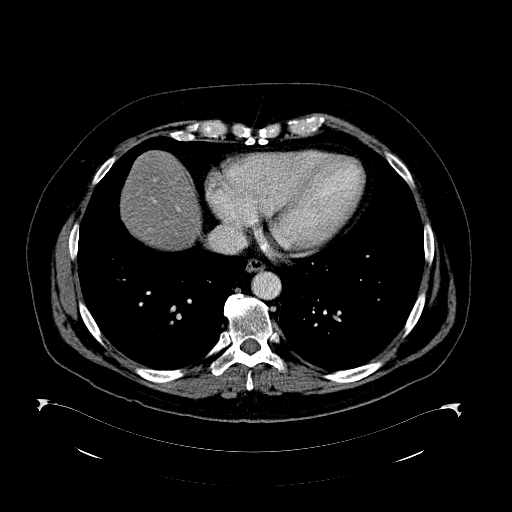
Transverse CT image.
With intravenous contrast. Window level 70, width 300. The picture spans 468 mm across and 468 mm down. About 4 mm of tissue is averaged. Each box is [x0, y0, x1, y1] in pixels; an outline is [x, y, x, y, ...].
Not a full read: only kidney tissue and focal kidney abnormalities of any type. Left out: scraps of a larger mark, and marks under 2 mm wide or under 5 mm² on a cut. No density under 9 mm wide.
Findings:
The slice lies above the level of the kidneys, by about 8 cm; no kidney tissue is cut.